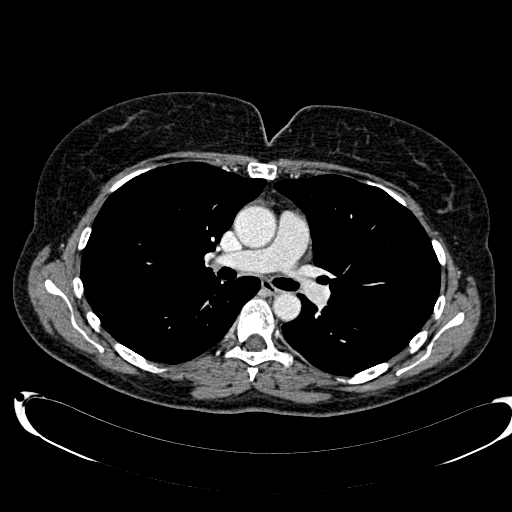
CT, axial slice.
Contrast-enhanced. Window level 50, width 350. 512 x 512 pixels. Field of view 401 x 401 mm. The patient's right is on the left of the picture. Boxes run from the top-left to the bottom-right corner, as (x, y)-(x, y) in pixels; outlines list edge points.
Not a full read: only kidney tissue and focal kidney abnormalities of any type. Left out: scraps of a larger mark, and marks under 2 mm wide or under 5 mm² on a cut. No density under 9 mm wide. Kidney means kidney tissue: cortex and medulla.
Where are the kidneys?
No kidney is on this slice, which lies roughly 16 cm above the level of the kidneys.
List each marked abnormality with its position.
None.